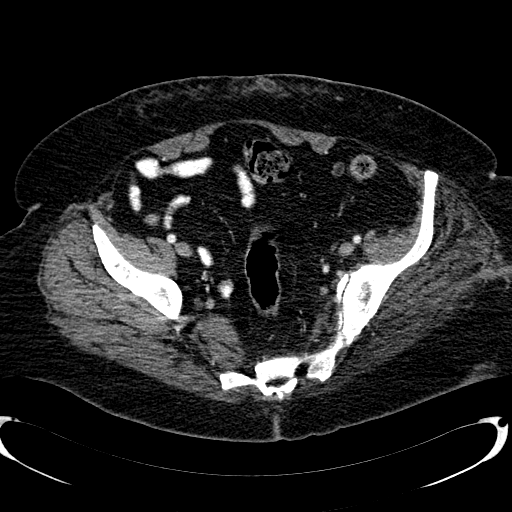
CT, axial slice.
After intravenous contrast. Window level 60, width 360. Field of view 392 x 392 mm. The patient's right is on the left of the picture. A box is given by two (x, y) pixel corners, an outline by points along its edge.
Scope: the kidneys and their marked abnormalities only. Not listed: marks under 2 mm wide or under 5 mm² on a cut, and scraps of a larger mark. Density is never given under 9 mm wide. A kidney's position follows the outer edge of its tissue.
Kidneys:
This slice is about 12 cm below the level of the kidneys and shows no kidney.